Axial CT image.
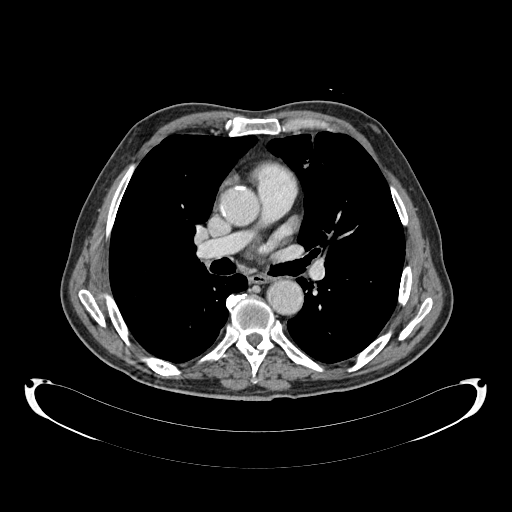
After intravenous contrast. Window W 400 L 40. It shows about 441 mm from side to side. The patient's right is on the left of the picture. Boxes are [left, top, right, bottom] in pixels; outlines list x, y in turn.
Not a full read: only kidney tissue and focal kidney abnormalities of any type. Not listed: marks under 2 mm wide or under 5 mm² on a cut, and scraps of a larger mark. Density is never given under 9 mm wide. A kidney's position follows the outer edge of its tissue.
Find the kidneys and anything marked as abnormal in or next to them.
This slice is about 14 cm above the level of the kidneys and shows no kidney.